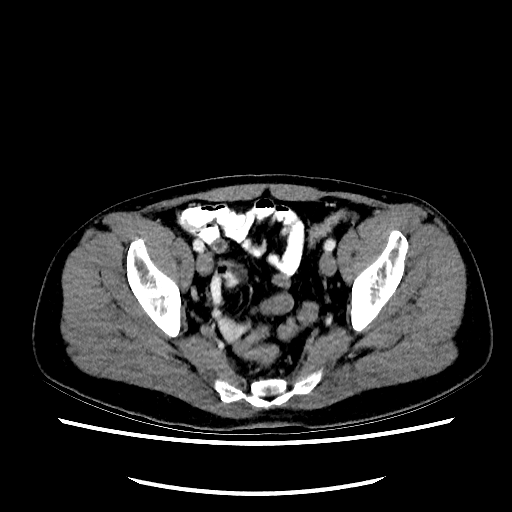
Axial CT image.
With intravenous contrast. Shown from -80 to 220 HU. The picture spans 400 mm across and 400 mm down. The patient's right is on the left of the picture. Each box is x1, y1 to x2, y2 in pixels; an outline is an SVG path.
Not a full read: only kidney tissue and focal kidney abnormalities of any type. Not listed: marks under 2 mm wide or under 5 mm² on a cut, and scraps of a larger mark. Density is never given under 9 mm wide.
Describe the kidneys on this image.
This slice is roughly 14 cm below the level of the kidneys and shows no kidney.